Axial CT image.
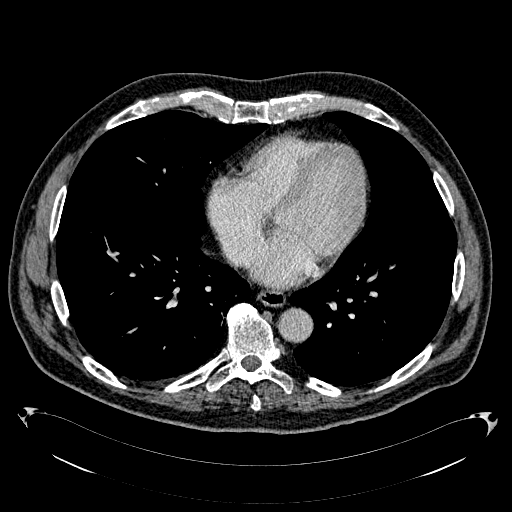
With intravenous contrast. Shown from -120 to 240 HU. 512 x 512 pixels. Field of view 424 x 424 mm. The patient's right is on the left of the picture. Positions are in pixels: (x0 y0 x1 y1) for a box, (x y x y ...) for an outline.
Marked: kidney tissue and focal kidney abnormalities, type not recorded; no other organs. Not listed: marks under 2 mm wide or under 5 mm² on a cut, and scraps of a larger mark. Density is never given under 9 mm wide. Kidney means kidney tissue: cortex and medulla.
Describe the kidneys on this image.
This slice is about 9 cm above the level of the kidney and shows no kidney.